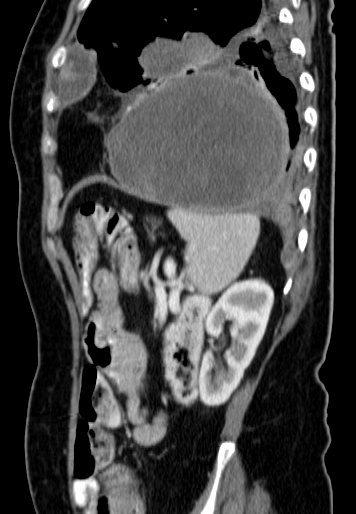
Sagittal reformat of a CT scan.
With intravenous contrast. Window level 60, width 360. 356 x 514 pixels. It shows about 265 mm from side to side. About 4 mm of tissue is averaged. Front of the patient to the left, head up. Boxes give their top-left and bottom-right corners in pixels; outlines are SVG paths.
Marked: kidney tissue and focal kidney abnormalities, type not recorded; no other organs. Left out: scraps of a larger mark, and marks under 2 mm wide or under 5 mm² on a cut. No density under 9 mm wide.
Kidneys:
Left kidney tissue: outline M250 279H262L270 286L274 292V304L270 313L267 326L251 363L243 373L239 385L227 401L220 405L209 407L202 401L199 391V375L202 361L205 357L211 361V374L214 378L222 374L226 370L227 359L235 347L238 330L233 321L227 320L223 323L222 333L213 336L207 331L206 321L211 310L219 298L234 283Z.
The left kidney shows no marked abnormality here.